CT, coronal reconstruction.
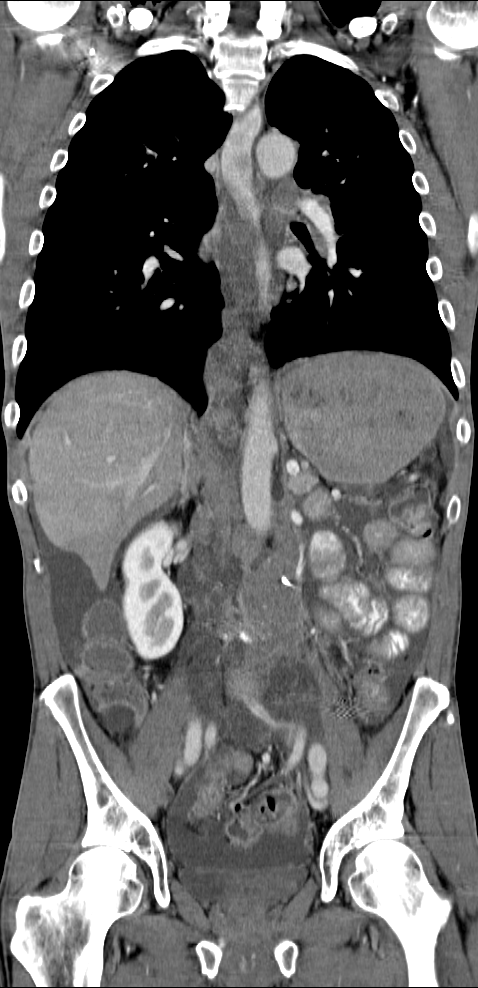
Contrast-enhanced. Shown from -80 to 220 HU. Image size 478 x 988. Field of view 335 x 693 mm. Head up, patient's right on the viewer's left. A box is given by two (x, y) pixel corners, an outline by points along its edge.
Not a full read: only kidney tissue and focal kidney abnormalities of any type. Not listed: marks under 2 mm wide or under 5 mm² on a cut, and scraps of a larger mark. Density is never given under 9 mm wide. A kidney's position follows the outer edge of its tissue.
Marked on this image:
Right kidney tissue: (121, 522)-(185, 663). No left kidney on this image.
The right kidney shows no marked focal lesion here.